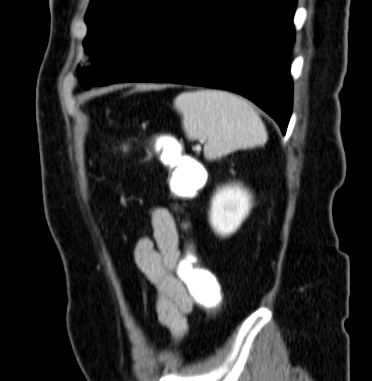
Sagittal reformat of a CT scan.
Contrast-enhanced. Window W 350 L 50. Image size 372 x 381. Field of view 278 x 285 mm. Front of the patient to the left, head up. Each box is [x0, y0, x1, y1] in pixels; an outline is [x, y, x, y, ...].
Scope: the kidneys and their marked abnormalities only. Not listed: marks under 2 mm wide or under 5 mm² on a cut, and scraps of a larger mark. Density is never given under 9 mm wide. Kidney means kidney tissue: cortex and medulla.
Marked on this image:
Left kidney [208, 182, 253, 240].
No focal lesion is recorded in the left kidney on this cut.